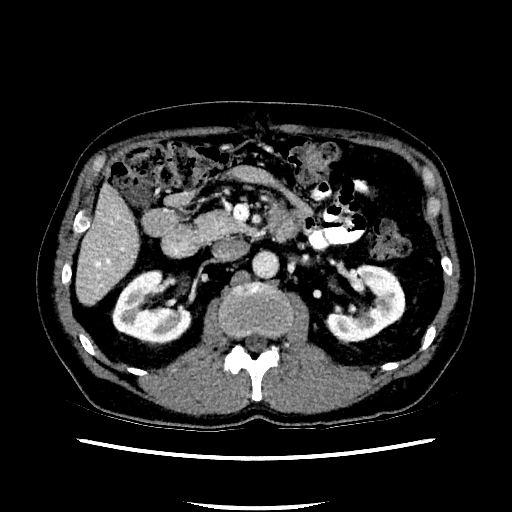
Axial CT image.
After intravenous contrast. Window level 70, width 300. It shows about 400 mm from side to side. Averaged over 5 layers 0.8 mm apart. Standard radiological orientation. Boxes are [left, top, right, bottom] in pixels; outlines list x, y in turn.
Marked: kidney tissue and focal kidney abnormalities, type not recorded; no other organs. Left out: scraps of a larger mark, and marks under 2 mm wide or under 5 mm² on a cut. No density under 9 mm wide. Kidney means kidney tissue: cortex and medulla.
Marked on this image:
The right renal parenchyma is at [111, 269, 193, 346]; the slice crosses its interpolar region. Left kidney [324, 263, 407, 344]; the slice crosses its interpolar region.
No focal abnormality is marked in either kidney on this image.